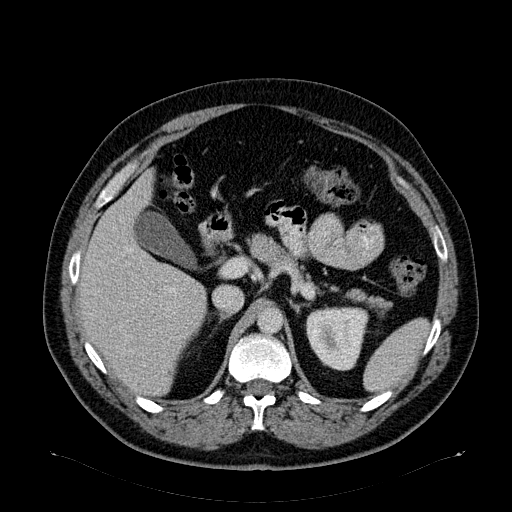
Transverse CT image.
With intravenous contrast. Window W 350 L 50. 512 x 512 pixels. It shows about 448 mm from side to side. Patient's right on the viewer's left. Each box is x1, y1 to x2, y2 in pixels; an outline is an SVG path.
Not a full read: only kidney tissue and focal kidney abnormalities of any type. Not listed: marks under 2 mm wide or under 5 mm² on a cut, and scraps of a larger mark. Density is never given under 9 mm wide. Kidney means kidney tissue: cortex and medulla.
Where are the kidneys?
This cut lies at the very end of the right kidney. Left kidney tissue: x1=304 y1=307 x2=368 y2=372, at the level of its upper third.
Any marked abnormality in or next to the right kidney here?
No.
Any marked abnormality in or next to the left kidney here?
No. No focal lesion is recorded in the left kidney on this cut.